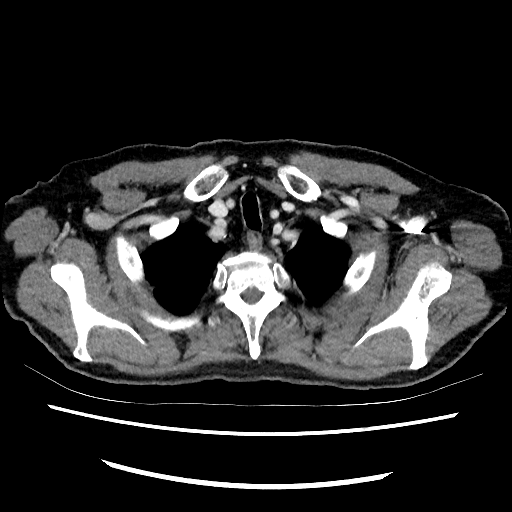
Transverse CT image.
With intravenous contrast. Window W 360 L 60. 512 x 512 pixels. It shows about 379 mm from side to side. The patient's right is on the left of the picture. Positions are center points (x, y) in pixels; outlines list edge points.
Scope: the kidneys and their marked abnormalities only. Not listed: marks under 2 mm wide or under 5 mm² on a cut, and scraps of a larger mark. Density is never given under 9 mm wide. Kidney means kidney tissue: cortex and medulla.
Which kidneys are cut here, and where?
The slice lies above the level of the kidneys, by roughly 27 cm; no kidney tissue is cut.
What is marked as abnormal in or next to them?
None.